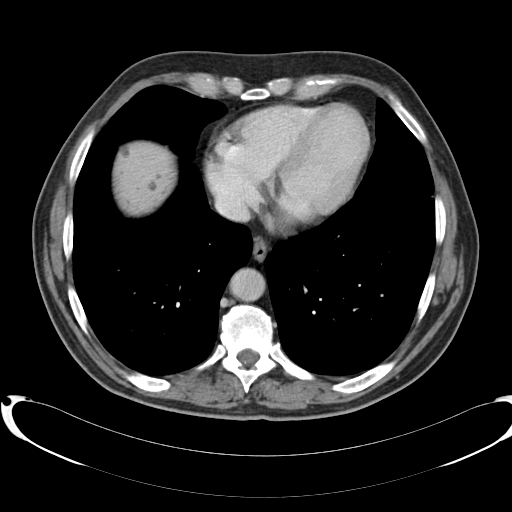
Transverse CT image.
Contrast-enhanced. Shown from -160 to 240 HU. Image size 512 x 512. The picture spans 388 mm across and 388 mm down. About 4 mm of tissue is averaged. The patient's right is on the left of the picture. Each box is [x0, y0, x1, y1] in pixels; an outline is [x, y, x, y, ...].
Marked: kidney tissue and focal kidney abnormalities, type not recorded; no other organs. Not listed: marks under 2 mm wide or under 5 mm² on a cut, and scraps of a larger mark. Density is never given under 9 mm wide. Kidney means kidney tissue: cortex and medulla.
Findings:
The slice lies above the level of the kidneys, by about 10 cm; no kidney tissue is cut.